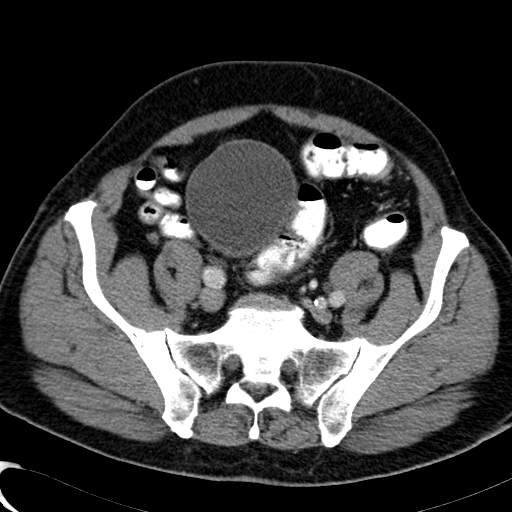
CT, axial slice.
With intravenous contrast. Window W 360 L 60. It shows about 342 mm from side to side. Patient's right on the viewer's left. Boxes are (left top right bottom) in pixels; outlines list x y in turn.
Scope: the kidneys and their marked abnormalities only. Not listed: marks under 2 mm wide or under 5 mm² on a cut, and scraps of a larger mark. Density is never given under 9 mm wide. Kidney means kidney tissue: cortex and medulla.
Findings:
The slice lies below the level of the kidneys, by roughly 6 cm; no kidney tissue is cut.